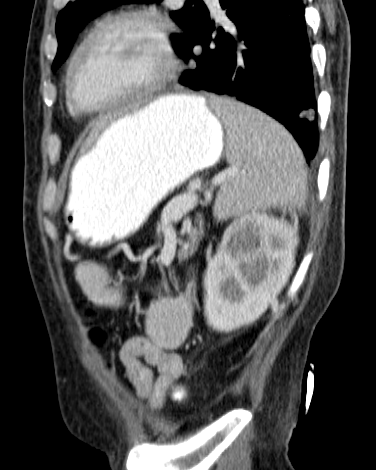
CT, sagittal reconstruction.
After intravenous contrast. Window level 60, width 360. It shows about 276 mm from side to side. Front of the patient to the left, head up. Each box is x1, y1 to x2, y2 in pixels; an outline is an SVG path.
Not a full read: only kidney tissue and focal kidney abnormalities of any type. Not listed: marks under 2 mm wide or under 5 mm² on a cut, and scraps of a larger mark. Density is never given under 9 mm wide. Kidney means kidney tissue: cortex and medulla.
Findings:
Left kidney tissue: outline M251 215L275 217L288 224L295 231L296 244L295 253L292 261L293 265L291 273L287 277L285 285L272 298L262 314L257 318L237 327L234 330H219L214 328L210 324L205 310V287L208 264L214 257L228 228L238 219Z.
No focal abnormality is recorded in the left kidney on this cut.